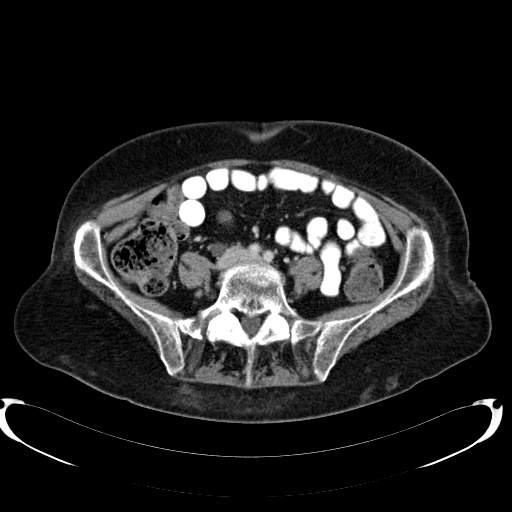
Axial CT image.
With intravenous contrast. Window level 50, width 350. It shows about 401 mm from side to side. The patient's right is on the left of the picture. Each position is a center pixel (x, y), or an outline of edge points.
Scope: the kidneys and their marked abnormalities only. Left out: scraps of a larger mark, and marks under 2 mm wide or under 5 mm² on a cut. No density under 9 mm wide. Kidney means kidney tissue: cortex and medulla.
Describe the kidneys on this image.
No kidney is on this slice, which lies roughly 3 cm below the level of the kidneys.